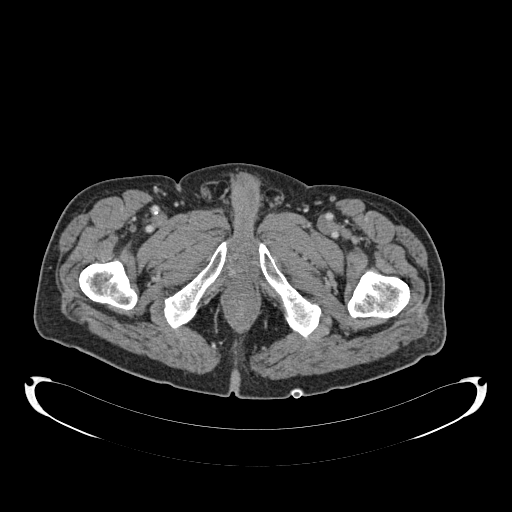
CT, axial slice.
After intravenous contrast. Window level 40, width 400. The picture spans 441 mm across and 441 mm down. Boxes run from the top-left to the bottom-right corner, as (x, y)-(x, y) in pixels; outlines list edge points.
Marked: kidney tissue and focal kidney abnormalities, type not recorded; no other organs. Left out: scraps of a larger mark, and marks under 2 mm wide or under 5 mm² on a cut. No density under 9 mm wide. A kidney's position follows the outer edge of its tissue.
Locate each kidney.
No kidney is on this slice, which lies about 17 cm below the level of the kidneys.
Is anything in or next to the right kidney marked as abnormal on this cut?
No.
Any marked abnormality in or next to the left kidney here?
No.